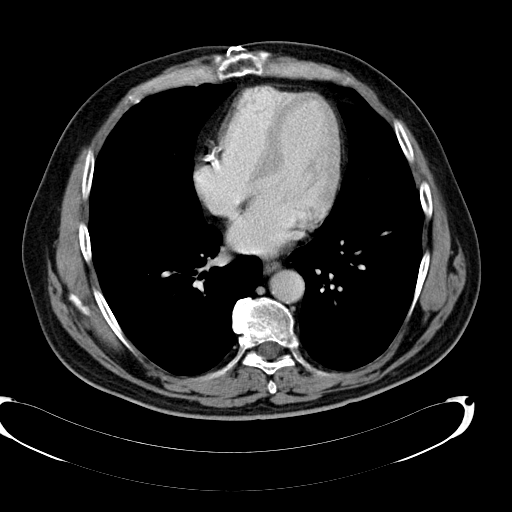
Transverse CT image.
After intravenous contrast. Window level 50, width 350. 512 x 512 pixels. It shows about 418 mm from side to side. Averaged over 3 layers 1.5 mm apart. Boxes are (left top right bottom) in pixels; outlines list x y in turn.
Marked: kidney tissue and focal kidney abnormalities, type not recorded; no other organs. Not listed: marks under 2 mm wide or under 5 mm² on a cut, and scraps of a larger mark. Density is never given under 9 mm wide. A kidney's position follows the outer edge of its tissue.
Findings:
This slice is roughly 11 cm above the level of the kidneys and shows no kidney.